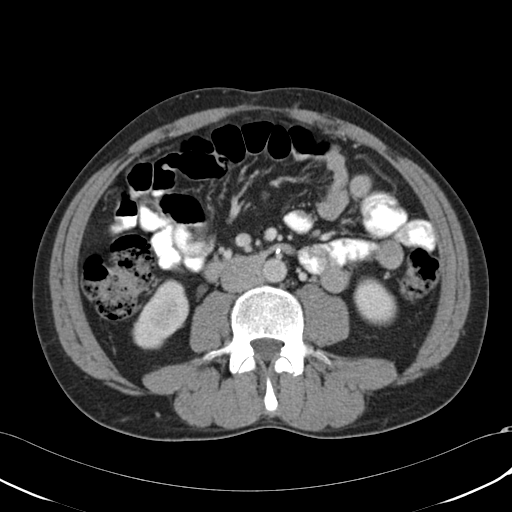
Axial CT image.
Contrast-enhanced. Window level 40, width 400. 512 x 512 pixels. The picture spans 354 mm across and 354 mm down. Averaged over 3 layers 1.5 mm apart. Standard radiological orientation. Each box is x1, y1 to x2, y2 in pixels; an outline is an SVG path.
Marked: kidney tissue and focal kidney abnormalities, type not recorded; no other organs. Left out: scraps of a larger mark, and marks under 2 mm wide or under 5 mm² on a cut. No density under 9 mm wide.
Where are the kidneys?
Right kidney tissue: outline M169 281L182 285L188 303V314L174 332L167 337L160 346L157 348L141 347L136 342L134 336L135 325L142 314L144 308L151 301L154 295L165 283Z; the slice crosses its lower third. Left kidney tissue: outline M366 280H373L377 282L394 302L395 312L393 317L386 322H375L367 319L361 313L355 302V294L357 288L362 282Z, cut through its lower third.
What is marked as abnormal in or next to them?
No focal abnormality is marked in either kidney on this image.